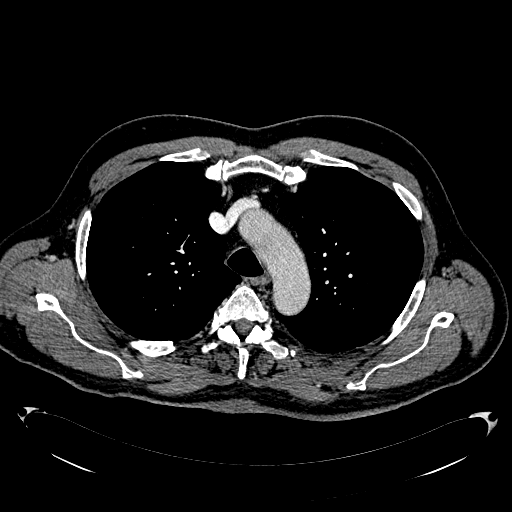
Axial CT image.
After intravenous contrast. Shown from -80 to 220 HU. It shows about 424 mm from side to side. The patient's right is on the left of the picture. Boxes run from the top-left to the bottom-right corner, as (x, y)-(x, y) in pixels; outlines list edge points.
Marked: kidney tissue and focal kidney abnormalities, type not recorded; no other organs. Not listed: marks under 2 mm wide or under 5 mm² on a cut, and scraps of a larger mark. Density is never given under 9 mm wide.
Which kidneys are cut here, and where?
The slice lies above the level of the kidney, by roughly 21 cm; no kidney tissue is cut.
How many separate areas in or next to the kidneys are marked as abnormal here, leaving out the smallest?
None.